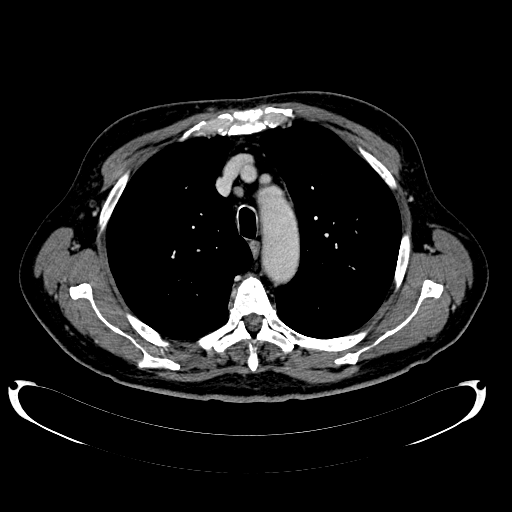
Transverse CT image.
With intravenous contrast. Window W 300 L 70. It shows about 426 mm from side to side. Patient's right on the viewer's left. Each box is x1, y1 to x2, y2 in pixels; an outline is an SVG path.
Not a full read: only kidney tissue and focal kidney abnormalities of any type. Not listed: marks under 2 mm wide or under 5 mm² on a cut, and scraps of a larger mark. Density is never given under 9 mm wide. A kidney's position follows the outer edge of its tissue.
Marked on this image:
This slice is roughly 20 cm above the level of the kidneys and shows no kidney.